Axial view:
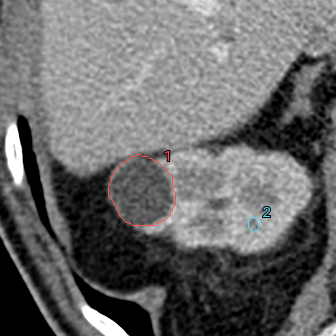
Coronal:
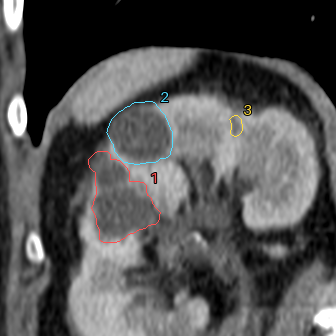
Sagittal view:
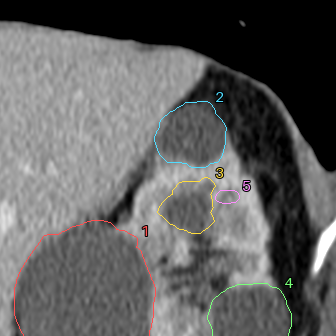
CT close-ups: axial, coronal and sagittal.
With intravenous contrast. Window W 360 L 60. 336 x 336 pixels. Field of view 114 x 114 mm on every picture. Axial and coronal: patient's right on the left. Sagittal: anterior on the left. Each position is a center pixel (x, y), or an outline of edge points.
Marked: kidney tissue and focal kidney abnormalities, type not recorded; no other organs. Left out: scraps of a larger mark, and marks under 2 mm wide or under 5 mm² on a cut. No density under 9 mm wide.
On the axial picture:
Right kidney tissue: outline (222, 145) (257, 145) (261, 148) (274, 150) (282, 155) (287, 155) (292, 160) (296, 161) (298, 166) (306, 174) (311, 184) (311, 198) (308, 202) (308, 211) (303, 216) (301, 223) (287, 239) (275, 242) (275, 246) (250, 257) (245, 254) (233, 252) (226, 247) (208, 247) (204, 251) (200, 250) (184, 254) (175, 247) (169, 246) (162, 239) (146, 236) (130, 227) (131, 223) (154, 224) (164, 219) (169, 214) (174, 204) (171, 177) (157, 163) (153, 162) (154, 158) (167, 158) (182, 148) (209, 148) (210, 154) (214, 158) (217, 158) (222, 154) (222, 149) (220, 146).
1. Focal lesion of the right kidney, lateral part, 24 x 22 mm, attenuation near 5 HU, near water density.
2. Right renal focal lesion, smaller than 5 mm in this plane.
Marked but not outlined on the picture:
Right renal focal lesion, at center (215, 151); under 5 mm on this cut.
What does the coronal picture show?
Right kidney tissue: in two parts, outline (91, 170) (97, 171) (98, 175) (98, 195) (93, 207) (98, 217) (101, 238) (105, 241) (116, 241) (138, 228) (147, 227) (148, 230) (144, 235) (141, 254) (126, 278) (134, 295) (135, 305) (138, 307) (149, 308) (157, 312) (167, 312) (172, 308) (173, 300) (178, 294) (187, 294) (192, 298) (198, 299) (207, 309) (207, 319) (199, 332) (199, 335) (77, 335) (75, 319) (67, 309) (67, 291) (70, 277) (76, 264) (80, 260) (84, 249) (79, 235) (78, 224) (80, 216) (84, 212) (88, 191) (88, 172) and outline (203, 92) (215, 95) (230, 95) (240, 103) (250, 107) (265, 104) (282, 104) (300, 117) (316, 145) (316, 154) (321, 178) (316, 195) (310, 206) (291, 226) (286, 228) (260, 228) (254, 226) (248, 214) (247, 203) (248, 198) (259, 186) (244, 174) (237, 174) (229, 180) (214, 178) (209, 163) (204, 158) (196, 156) (187, 157) (177, 164) (186, 177) (188, 188) (177, 207) (177, 212) (166, 219) (159, 220) (159, 213) (145, 194) (145, 186) (143, 184) (129, 183) (126, 169) (119, 162) (110, 161) (107, 153) (98, 151) (103, 143) (111, 139) (115, 144) (117, 152) (125, 161) (155, 161) (160, 157) (167, 156) (171, 147) (171, 133) (163, 115) (156, 107) (157, 102) (172, 95) (193, 95) (cut off by the picture's edge).
1. 31 x 23 mm focal lesion of the right kidney, lateral part.
2. Focal lesion of the right kidney, 22 x 22 mm.
3. The right kidney has a focal lesion of 6 x 4 mm.
Marked but not outlined on the picture:
Focal lesion of the right kidney, at center (71, 323); cut off by the picture's edge.
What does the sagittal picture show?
Right kidney tissue: outline (225, 132) (234, 140) (244, 167) (254, 176) (256, 189) (262, 206) (262, 213) (269, 227) (267, 252) (270, 270) (279, 288) (271, 289) (266, 285) (256, 285) (241, 286) (224, 291) (226, 279) (234, 266) (223, 260) (220, 250) (212, 242) (200, 239) (194, 246) (185, 263) (177, 271) (169, 272) (166, 269) (162, 270) (166, 278) (177, 285) (181, 290) (183, 304) (185, 306) (200, 312) (210, 311) (209, 318) (214, 327) (215, 335) (147, 335) (152, 315) (153, 286) (140, 253) (135, 248) (135, 239) (123, 232) (116, 231) (113, 225) (127, 216) (138, 200) (145, 176) (155, 172) (149, 167) (150, 155) (154, 143) (157, 143) (161, 154) (168, 161) (185, 161) (192, 166) (204, 166) (212, 161) (216, 161) (220, 157) (224, 144) (partly outside the picture).
1. Focal lesion of the right kidney, partly outside the picture.
2. 24 x 23 mm focal lesion of the right kidney.
3. 21 x 18 mm focal lesion of the right kidney.
4. Focal lesion of the right kidney, cut off by the picture's edge.
5. Right renal focal lesion, posterior part.
The focal lesion at center (142, 190) (axial), center (124, 197) (coronal) and center (190, 134) (sagittal) is one and the same: right kidney, 23 mm wide, 23 mm deep and 30 mm tall on these cuts.